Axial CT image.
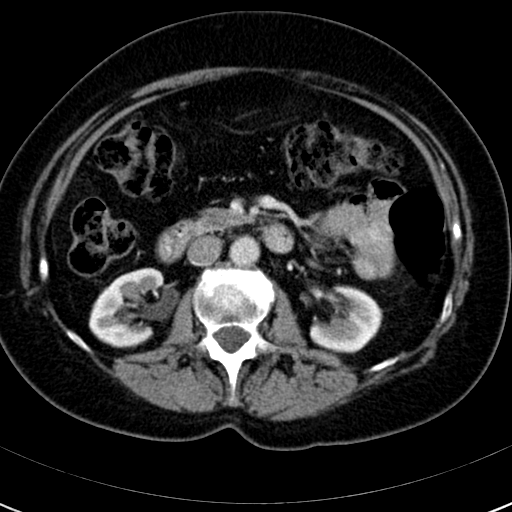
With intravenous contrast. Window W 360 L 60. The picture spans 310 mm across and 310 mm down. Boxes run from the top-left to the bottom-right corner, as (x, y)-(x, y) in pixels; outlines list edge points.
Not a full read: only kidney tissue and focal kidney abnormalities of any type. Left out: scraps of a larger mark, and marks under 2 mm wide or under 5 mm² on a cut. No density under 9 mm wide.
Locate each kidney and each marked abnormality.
The right renal parenchyma is at (87, 266)-(165, 348). The left renal parenchyma is at (309, 284)-(384, 354).
The right kidney shows no marked focal abnormality here.